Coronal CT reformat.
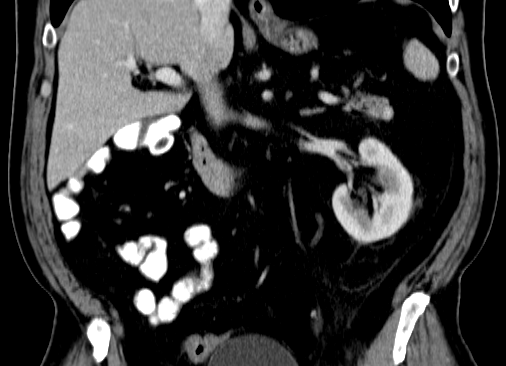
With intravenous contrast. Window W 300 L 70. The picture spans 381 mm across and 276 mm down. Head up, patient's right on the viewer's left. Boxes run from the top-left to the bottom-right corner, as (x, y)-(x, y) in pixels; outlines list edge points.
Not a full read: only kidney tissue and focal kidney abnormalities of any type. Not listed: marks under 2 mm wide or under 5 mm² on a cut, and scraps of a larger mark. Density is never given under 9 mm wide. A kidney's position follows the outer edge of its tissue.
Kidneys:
No right kidney on this image. The left renal parenchyma is at (330, 135)-(415, 246).
No focal abnormality is marked in the left kidney on this image.